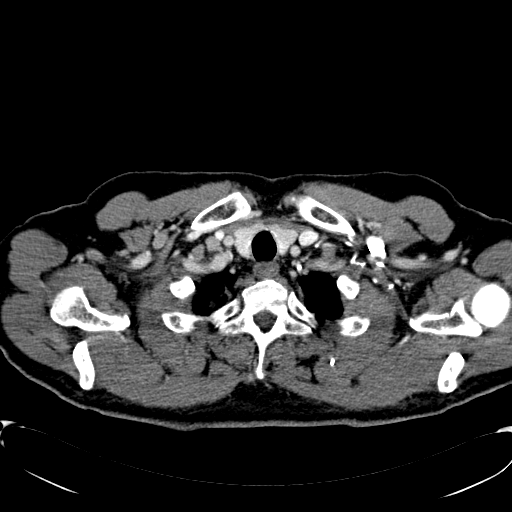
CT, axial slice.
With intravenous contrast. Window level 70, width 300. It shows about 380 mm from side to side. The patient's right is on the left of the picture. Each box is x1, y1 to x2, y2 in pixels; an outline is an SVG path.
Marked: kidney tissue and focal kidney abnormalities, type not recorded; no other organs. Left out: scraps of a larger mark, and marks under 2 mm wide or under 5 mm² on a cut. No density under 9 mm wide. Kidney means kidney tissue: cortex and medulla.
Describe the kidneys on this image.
This slice is roughly 26 cm above the level of the kidney and shows no kidney.